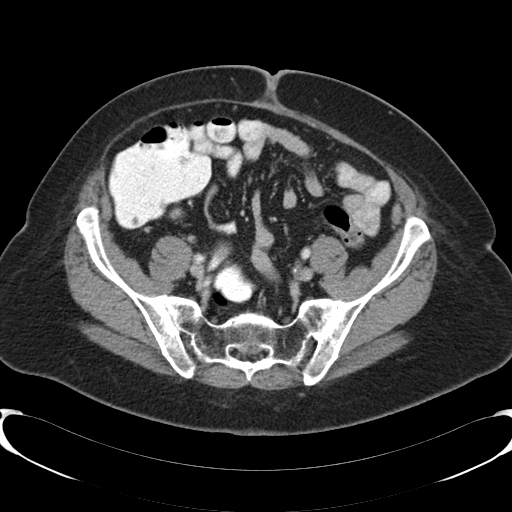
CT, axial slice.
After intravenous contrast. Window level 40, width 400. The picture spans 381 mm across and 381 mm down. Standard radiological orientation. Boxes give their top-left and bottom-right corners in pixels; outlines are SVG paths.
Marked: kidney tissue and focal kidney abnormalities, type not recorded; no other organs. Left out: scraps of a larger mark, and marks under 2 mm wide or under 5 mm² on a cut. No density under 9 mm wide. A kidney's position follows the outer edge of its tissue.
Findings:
This slice is roughly 7 cm below the level of the kidneys and shows no kidney.